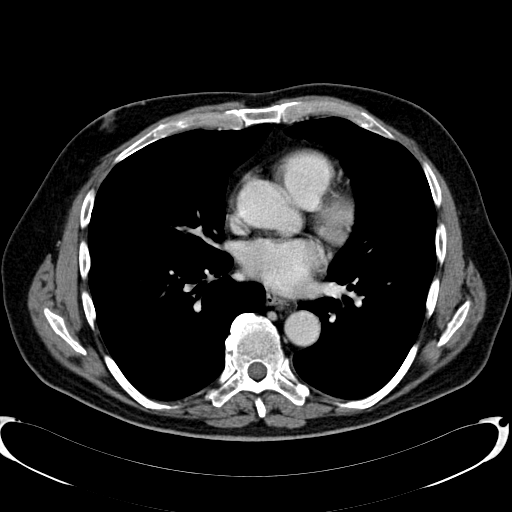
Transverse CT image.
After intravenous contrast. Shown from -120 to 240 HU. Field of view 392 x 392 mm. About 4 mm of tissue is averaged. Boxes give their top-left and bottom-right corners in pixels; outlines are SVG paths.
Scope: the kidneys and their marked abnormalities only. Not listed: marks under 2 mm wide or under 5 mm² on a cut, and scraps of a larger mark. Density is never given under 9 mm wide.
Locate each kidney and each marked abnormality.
The slice lies above the level of the kidneys, by roughly 12 cm; no kidney tissue is cut.